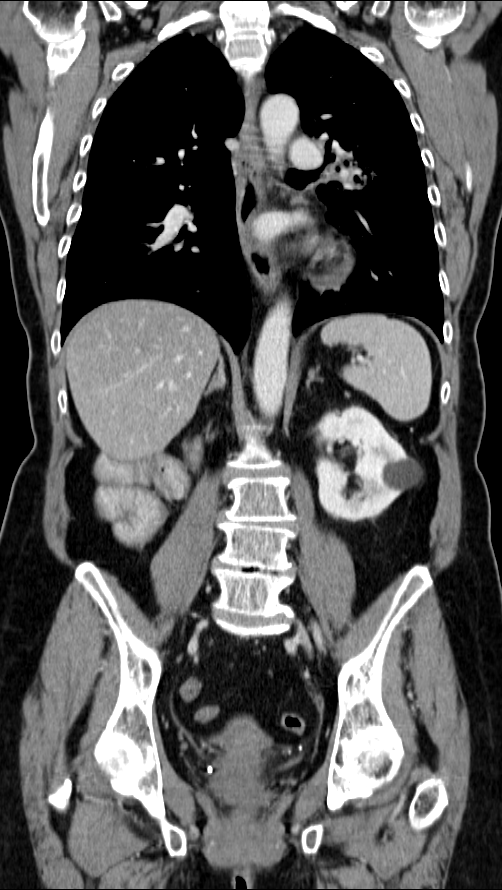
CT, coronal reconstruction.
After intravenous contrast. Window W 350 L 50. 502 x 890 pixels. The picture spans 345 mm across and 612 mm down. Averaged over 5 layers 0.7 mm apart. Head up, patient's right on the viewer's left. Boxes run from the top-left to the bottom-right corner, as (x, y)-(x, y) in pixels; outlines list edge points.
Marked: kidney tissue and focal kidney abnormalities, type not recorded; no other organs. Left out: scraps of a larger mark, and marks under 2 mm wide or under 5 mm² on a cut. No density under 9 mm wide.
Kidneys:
The right kidney is absent. Left kidney tissue: outline (351, 406) (362, 407) (372, 413) (383, 424) (384, 429) (399, 443) (407, 455) (407, 458) (399, 461) (390, 461) (383, 470) (383, 480) (385, 484) (388, 487) (399, 491) (399, 495) (378, 516) (367, 519) (343, 519) (332, 515) (325, 509) (318, 492) (319, 482) (317, 465) (322, 458) (341, 465) (344, 468) (348, 478) (348, 485) (345, 490) (348, 497) (351, 497) (354, 494) (356, 485) (361, 482) (361, 481) (357, 479) (359, 452) (354, 446) (345, 438) (339, 439) (336, 442) (328, 442) (322, 445) (319, 443) (318, 439) (322, 433) (320, 424) (328, 413) (340, 413).
Abnormality of the left kidney, lateral part, 28 mm, at (382, 456)-(425, 492); about 5 HU inside, hypodense to the adjacent parenchyma (170 HU).